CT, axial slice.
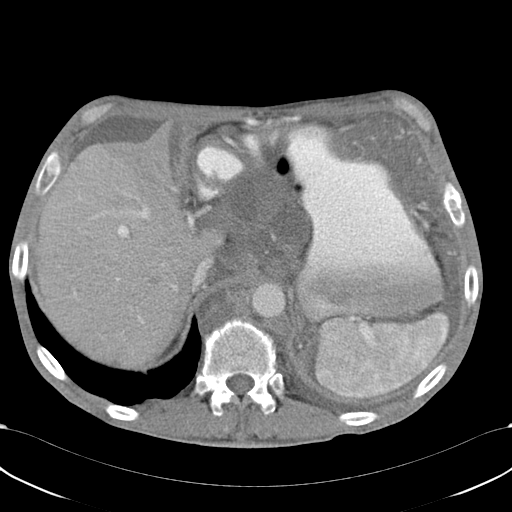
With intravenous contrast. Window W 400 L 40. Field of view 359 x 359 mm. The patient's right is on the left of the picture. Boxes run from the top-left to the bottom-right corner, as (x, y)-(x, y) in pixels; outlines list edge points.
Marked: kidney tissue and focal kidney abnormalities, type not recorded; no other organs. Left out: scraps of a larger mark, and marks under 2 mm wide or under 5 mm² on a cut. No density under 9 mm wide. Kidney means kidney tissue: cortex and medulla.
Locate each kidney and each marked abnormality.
The slice lies above the level of the kidney, by about 3 cm; no kidney tissue is cut.